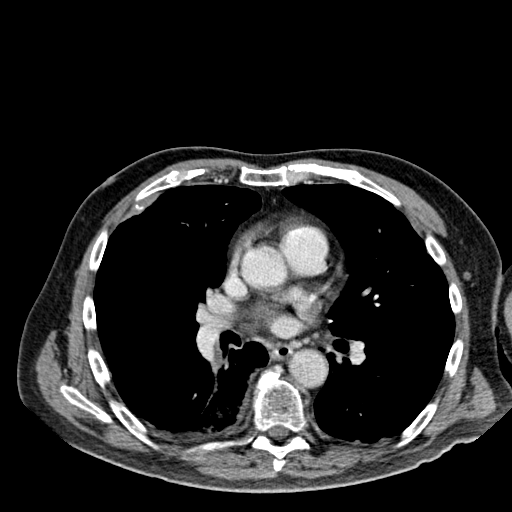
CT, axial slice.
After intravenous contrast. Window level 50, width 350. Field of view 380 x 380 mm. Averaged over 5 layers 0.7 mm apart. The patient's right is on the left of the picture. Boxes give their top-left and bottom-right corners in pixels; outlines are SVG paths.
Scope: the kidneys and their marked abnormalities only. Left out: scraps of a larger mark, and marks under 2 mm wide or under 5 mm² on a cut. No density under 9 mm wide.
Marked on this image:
No kidney is on this slice, which lies about 14 cm above the level of the kidney.